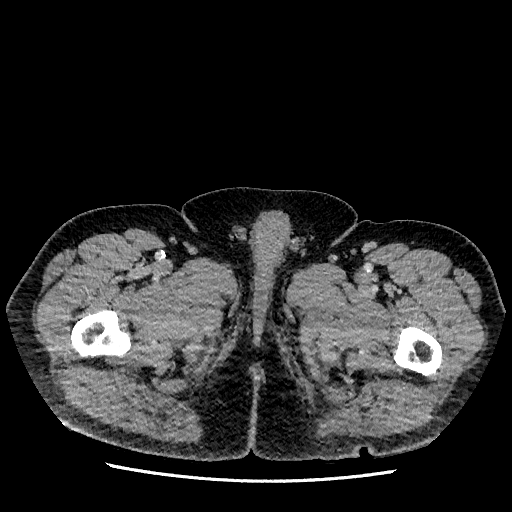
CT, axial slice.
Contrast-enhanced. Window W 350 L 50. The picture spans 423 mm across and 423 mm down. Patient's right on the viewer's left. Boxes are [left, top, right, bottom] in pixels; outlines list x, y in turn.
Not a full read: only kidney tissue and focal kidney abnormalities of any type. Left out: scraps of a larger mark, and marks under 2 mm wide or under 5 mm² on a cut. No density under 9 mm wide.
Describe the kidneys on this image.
This slice is about 21 cm below the level of the kidneys and shows no kidney.